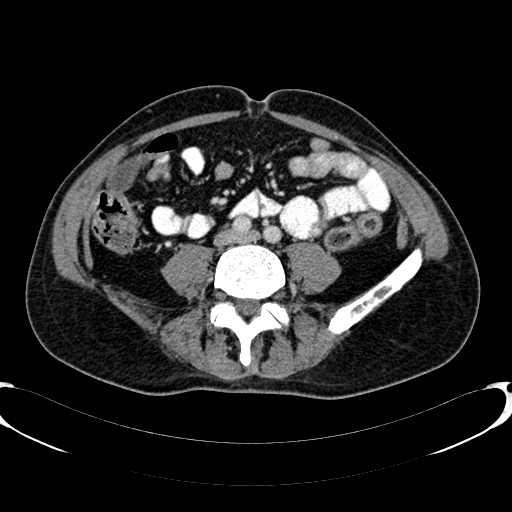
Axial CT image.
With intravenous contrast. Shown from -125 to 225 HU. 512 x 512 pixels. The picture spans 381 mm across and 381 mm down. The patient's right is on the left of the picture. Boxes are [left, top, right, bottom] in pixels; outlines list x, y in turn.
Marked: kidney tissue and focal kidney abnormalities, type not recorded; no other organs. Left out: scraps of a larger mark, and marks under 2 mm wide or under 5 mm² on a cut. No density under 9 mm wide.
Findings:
This slice is about 4 cm below the level of the kidneys and shows no kidney.